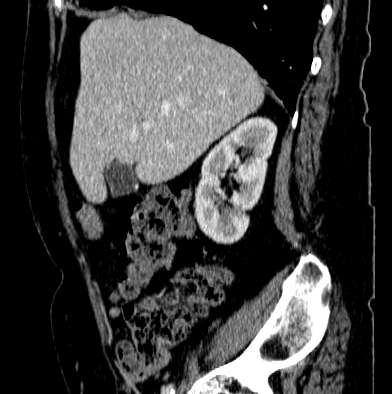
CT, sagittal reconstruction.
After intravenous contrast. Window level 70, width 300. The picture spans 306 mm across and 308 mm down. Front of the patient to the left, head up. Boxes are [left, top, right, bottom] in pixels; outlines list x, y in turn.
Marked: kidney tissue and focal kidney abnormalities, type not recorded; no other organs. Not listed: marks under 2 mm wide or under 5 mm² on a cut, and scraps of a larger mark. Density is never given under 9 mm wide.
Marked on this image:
Right kidney tissue: outline [253, 117, 263, 117, 265, 119, 269, 119, 278, 127, 278, 134, 274, 142, 273, 150, 270, 153, 268, 160, 267, 172, 265, 174, 264, 184, 260, 193, 259, 201, 253, 209, 249, 209, 246, 212, 246, 216, 250, 219, 250, 223, 247, 226, 245, 234, 237, 242, 223, 246, 221, 244, 214, 242, 206, 234, 204, 234, 204, 232, 201, 230, 197, 222, 195, 207, 196, 188, 201, 179, 201, 168, 210, 150, 221, 142, 241, 123].